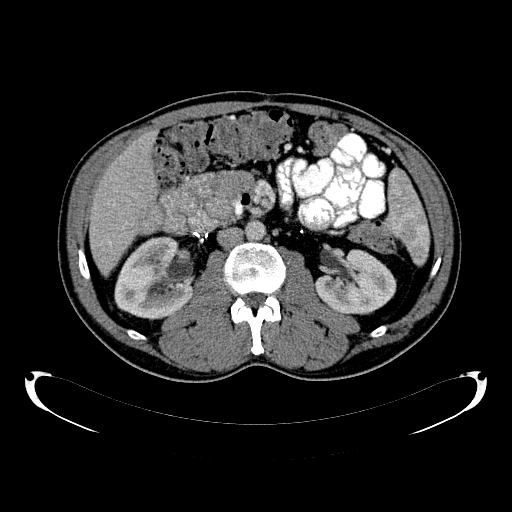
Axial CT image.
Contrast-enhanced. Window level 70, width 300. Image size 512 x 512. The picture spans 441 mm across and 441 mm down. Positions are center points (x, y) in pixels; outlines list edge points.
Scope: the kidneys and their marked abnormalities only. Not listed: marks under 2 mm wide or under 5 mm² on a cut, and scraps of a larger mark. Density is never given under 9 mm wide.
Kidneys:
Right kidney tissue: outline (160, 237) (171, 238) (178, 243) (178, 252) (174, 256) (166, 272) (168, 278) (171, 280) (175, 280) (176, 282) (182, 282) (183, 279) (188, 279) (192, 287) (192, 296) (182, 308) (174, 312) (172, 315) (159, 318) (138, 317) (122, 310) (118, 307) (115, 302) (115, 288) (118, 275) (120, 274) (125, 261) (128, 259) (132, 252) (134, 252) (145, 241), at the level of its middle third. Left kidney tissue: outline (352, 250) (365, 251) (372, 254) (379, 261) (381, 261) (395, 277) (395, 295) (387, 304) (385, 304) (382, 308) (374, 312) (353, 313) (352, 315) (347, 315) (346, 313) (341, 313) (332, 309) (320, 298) (318, 294) (316, 281) (318, 277) (325, 275) (330, 275) (334, 279) (339, 277) (347, 286) (358, 285) (356, 283) (359, 281) (359, 273) (350, 265) (347, 260) (349, 251), at the level of its middle third.
Focal abnormality of the right kidney, at center (185, 254); seen only at its margin on this cut.
No focal abnormality is recorded in the left kidney on this cut.